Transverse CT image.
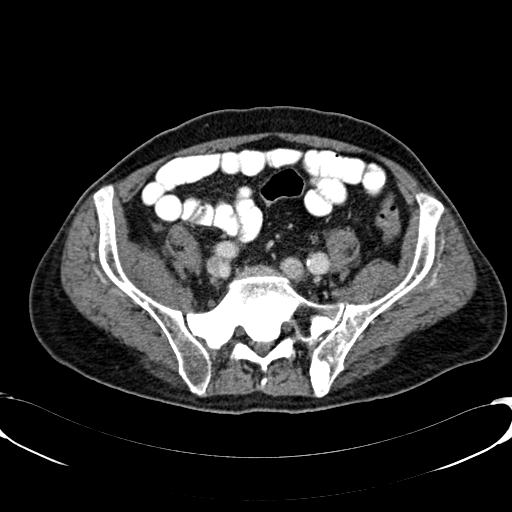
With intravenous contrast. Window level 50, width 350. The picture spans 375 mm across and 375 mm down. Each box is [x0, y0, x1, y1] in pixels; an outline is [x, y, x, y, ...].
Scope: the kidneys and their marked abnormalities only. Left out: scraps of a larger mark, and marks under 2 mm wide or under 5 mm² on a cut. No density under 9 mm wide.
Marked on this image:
No kidney is on this slice, which lies about 8 cm below the level of the kidneys.